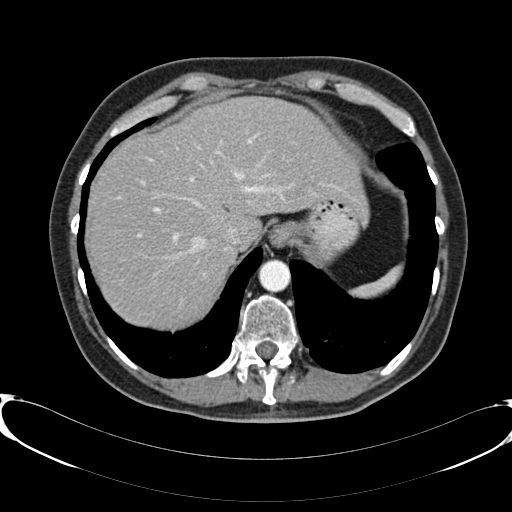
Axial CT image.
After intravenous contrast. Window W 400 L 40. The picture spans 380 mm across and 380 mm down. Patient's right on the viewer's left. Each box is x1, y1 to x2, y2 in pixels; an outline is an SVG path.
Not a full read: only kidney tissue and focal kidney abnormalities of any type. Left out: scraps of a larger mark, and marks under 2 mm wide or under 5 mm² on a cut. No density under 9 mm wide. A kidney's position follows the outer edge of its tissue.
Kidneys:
The slice lies above the level of the kidneys, by roughly 5 cm; no kidney tissue is cut.